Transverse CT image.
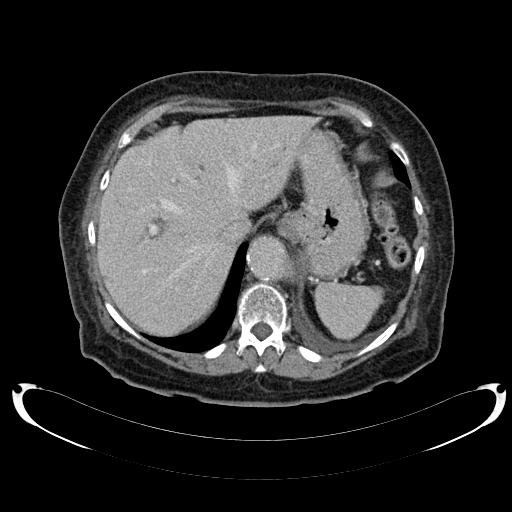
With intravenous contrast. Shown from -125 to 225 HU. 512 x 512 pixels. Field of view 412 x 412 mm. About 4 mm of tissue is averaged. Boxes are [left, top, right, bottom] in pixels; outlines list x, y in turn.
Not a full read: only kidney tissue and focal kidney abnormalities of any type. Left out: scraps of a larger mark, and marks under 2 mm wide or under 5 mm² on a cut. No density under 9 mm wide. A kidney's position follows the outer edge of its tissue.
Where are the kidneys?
The slice lies above the level of the kidneys, by about 3 cm; no kidney tissue is cut.
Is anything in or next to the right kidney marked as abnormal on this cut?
No.
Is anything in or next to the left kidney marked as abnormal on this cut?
No.